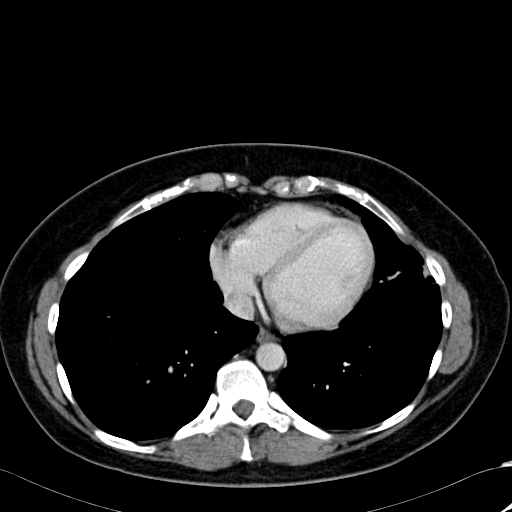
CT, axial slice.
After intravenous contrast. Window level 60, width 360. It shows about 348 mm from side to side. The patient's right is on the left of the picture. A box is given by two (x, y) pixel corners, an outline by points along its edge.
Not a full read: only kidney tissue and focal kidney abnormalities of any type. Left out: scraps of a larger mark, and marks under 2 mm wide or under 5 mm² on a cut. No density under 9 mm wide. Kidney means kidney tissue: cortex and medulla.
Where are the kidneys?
This slice is roughly 6 cm above the level of the kidneys and shows no kidney.
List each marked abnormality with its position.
None.